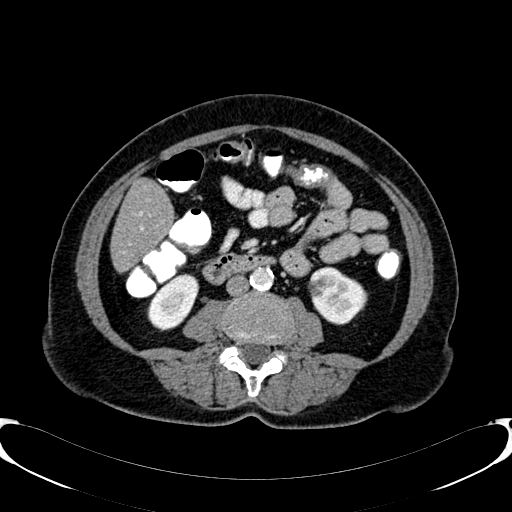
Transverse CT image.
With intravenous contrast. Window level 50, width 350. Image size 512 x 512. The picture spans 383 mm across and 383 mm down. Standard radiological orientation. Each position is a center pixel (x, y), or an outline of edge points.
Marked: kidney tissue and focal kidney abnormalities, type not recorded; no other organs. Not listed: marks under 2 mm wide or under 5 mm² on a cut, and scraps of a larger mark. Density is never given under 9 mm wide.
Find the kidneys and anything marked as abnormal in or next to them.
Right kidney tissue: outline (179, 275) (192, 275) (197, 280) (198, 293) (195, 302) (186, 319) (183, 322) (172, 329) (159, 329) (152, 324) (149, 318) (149, 307) (157, 292); the slice crosses its lower pole. Left kidney tissue: outline (328, 267) (335, 268) (345, 276) (348, 276) (360, 283) (366, 294) (366, 302) (363, 308) (350, 322) (345, 324) (336, 324) (328, 321) (314, 307) (312, 296) (322, 295) (322, 291) (320, 288) (324, 286) (325, 283) (323, 281) (310, 282) (310, 279) (314, 273) (319, 269); the slice crosses its lower pole.
Focal abnormality of the left kidney, medial part, 14 mm, at center (316, 288); about 40 HU inside, lower than the kidney tissue beside it (about 155 HU).
No focal abnormality is marked in the right kidney on this image.